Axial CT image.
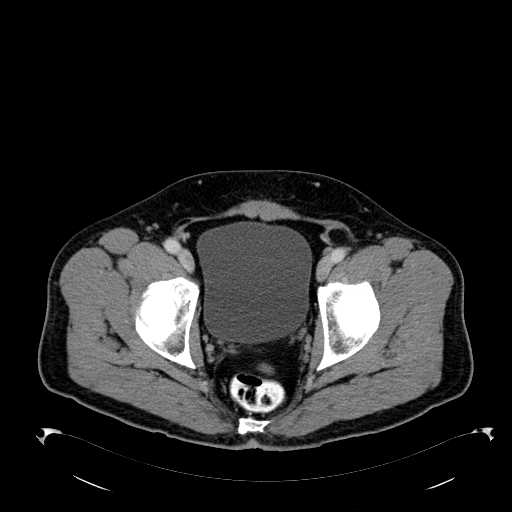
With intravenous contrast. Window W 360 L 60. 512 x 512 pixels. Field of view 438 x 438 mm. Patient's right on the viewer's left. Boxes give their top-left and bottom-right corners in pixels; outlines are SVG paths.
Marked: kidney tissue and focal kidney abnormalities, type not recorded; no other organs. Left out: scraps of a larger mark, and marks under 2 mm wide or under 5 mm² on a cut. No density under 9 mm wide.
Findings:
No kidney is on this slice, which lies about 14 cm below the level of the kidneys.